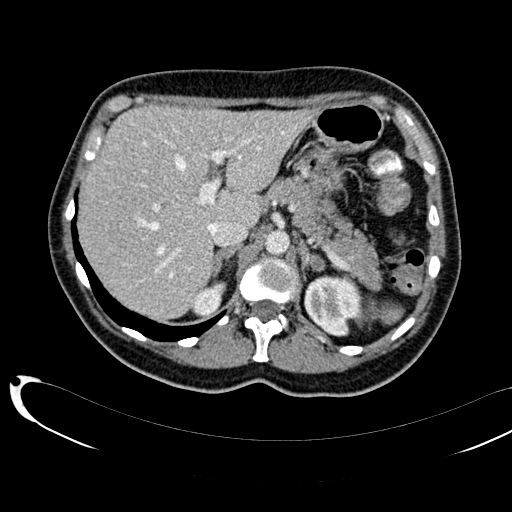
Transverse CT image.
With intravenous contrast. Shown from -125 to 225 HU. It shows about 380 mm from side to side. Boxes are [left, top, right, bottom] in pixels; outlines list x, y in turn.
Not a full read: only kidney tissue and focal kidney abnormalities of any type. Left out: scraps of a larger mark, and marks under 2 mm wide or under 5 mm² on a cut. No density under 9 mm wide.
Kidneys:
The right renal parenchyma is at [192, 283, 226, 316]; the slice crosses its upper third. Left kidney [303, 276, 362, 338], cut through its upper third.
No focal abnormality is marked in either kidney on this image.